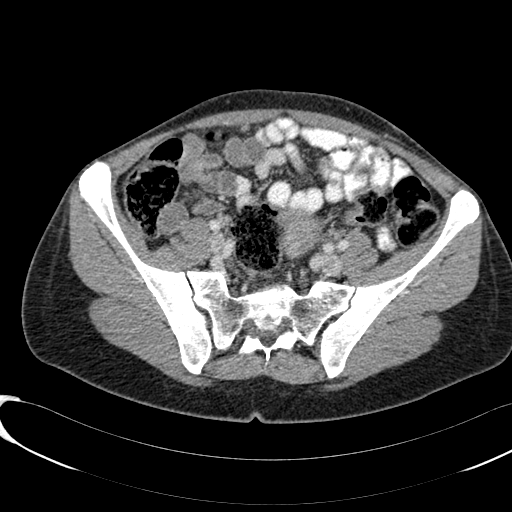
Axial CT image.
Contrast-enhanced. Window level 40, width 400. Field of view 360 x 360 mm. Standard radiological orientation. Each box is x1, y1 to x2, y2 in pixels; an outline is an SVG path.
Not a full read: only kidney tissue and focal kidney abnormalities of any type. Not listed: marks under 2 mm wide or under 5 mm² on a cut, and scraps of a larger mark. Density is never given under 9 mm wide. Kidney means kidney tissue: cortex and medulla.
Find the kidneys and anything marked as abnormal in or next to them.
No kidney is on this slice, which lies roughly 7 cm below the level of the kidneys.